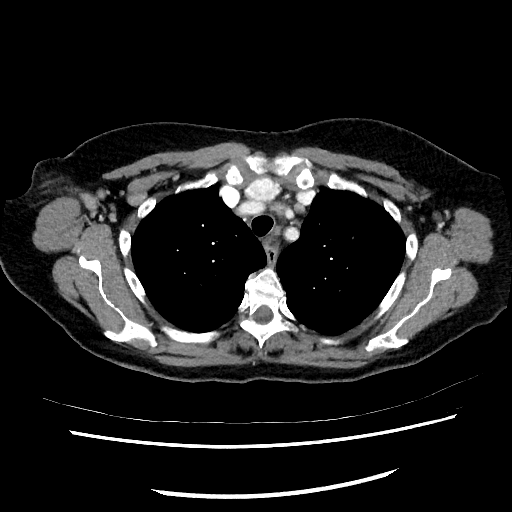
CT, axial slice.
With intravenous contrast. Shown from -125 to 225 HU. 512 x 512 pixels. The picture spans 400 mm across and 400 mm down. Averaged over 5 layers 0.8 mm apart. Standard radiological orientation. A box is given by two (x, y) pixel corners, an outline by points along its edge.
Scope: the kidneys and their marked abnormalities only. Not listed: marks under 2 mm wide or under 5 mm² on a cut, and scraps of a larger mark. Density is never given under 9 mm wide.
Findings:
This slice is roughly 19 cm above the level of the kidneys and shows no kidney.